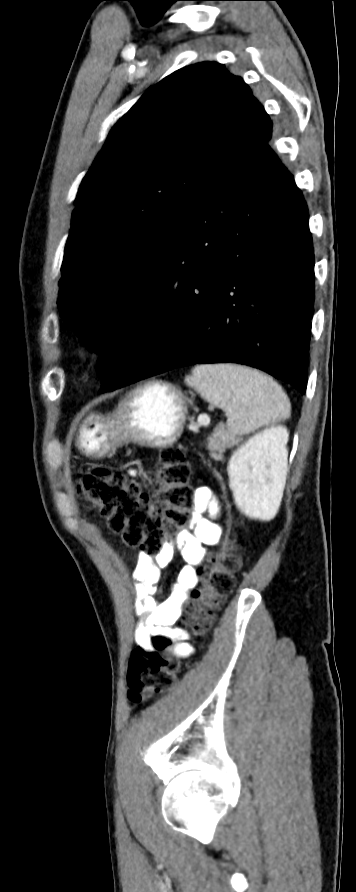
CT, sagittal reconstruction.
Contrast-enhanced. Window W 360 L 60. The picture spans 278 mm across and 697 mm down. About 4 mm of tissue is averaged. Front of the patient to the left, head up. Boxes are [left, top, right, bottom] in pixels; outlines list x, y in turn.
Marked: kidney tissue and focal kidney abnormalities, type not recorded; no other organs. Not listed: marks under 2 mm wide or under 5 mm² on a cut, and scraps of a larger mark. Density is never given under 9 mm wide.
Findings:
Left kidney tissue: outline [273, 426, 282, 427, 289, 436, 286, 445, 287, 473, 284, 484, 284, 493, 280, 507, 276, 515, 269, 520, 259, 520, 249, 516, 239, 509, 233, 498, 230, 487, 229, 468, 233, 458, 233, 454, 237, 450, 255, 435].
No focal abnormality is marked in the left kidney on this image.